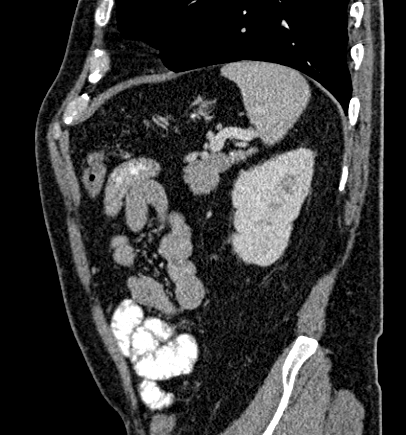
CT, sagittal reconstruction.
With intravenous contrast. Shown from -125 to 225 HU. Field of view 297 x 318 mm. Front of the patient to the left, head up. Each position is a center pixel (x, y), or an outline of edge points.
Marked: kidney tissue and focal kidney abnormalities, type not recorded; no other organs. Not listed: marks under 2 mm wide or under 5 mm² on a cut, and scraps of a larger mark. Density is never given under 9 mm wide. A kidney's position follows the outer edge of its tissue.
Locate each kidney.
Left kidney tissue: outline (297, 147) (306, 147) (312, 152) (313, 172) (307, 198) (297, 219) (293, 224) (293, 229) (290, 234) (289, 242) (282, 255) (274, 264) (268, 267) (259, 267) (256, 265) (248, 264) (241, 259) (233, 249) (233, 234) (235, 232) (235, 209) (233, 202) (231, 200) (231, 194) (233, 192) (235, 182) (243, 172) (247, 171) (253, 166) (258, 165) (275, 156) (279, 156) (283, 153) (289, 152).
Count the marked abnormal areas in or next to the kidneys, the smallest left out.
None.
No lesion is recorded in the left kidney on this cut.